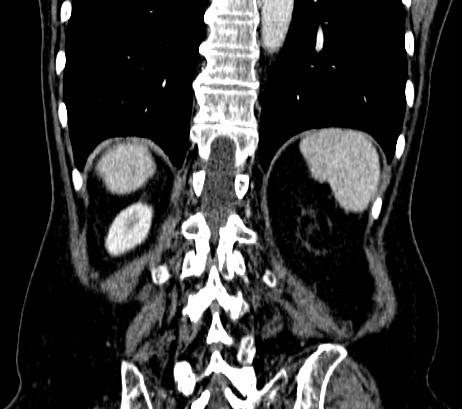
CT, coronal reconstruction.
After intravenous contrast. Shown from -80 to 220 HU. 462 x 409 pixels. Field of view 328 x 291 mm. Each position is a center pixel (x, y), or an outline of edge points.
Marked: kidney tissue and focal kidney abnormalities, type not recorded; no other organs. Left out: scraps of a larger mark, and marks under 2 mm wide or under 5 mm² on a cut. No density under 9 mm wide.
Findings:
Right kidney tissue: outline (136, 203) (145, 203) (147, 205) (151, 205) (151, 209) (153, 212) (150, 225) (151, 234) (135, 245) (130, 251) (122, 255) (113, 255) (110, 253) (106, 246) (106, 237) (108, 235) (111, 224) (119, 216) (118, 214) (128, 205) (134, 205). No left kidney on this image.
No focal abnormality is marked in the right kidney on this image.